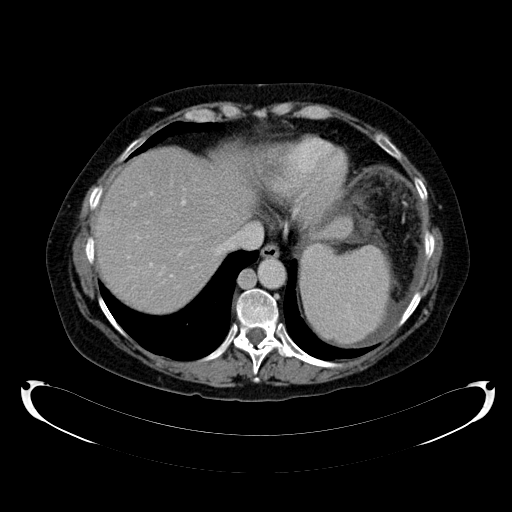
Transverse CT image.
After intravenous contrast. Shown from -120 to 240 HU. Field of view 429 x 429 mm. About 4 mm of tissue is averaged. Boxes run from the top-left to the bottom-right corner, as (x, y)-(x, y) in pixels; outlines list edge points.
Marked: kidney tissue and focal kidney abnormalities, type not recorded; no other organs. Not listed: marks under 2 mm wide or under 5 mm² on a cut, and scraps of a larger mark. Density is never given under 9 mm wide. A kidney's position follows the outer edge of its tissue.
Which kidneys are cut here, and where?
The slice lies above the level of the kidney, by about 5 cm; no kidney tissue is cut.
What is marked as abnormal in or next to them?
None.